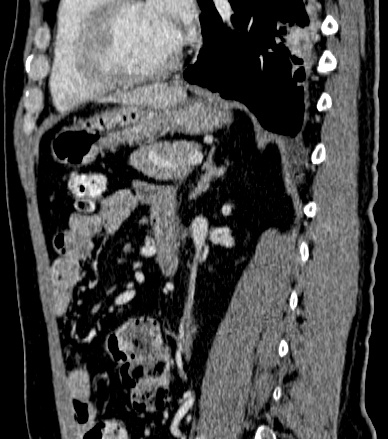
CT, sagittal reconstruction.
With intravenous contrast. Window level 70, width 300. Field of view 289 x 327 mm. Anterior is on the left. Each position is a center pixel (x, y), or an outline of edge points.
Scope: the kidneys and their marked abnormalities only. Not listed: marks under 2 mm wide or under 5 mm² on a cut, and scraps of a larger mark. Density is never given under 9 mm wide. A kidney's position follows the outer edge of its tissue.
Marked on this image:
No left kidney tissue is outlined on this cut, only the lesion.
[{"finding": "lesion", "kidney": "left", "notes": "only its edge is cut here", "location": "center (182, 236)"}]